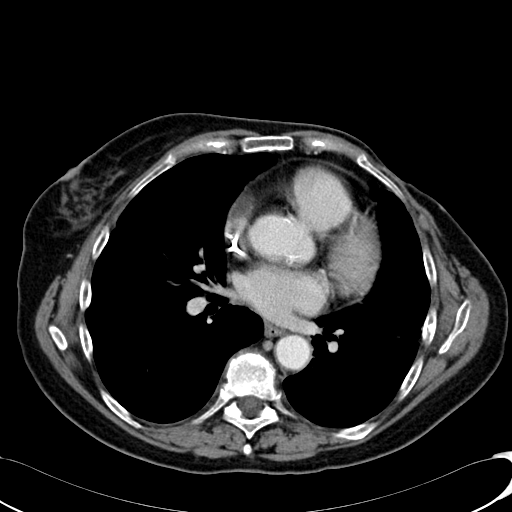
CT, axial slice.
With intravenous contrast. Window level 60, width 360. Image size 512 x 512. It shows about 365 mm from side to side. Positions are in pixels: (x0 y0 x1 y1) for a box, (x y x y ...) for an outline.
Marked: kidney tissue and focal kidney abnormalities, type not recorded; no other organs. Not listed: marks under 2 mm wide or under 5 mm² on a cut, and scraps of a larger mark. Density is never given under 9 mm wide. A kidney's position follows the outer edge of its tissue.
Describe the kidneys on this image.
This slice is about 9 cm above the level of the kidneys and shows no kidney.